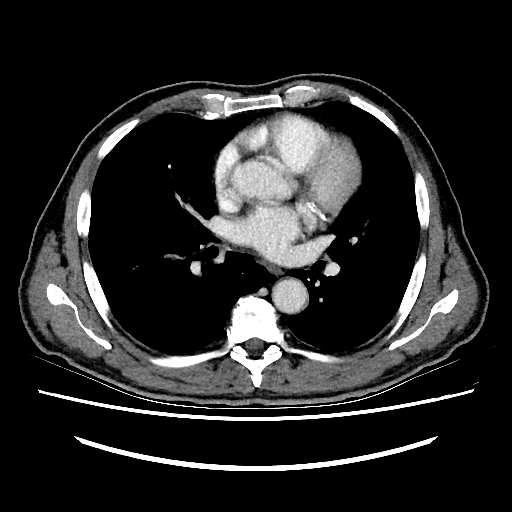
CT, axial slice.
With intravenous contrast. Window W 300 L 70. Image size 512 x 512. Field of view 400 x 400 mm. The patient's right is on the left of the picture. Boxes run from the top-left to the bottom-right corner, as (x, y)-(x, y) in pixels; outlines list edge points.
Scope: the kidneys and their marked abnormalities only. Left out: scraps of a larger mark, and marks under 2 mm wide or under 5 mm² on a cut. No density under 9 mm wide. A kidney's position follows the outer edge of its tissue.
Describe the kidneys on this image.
No kidney is on this slice, which lies about 10 cm above the level of the kidneys.